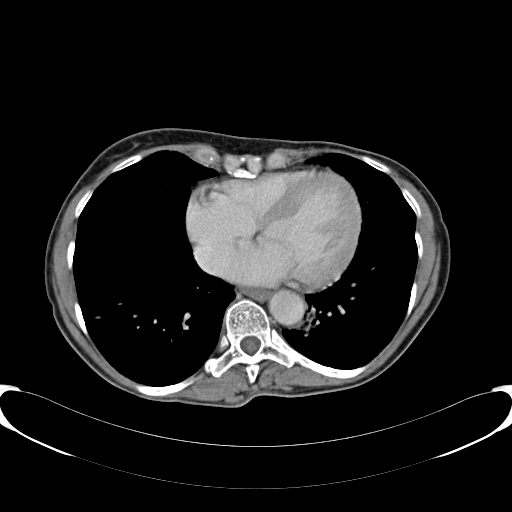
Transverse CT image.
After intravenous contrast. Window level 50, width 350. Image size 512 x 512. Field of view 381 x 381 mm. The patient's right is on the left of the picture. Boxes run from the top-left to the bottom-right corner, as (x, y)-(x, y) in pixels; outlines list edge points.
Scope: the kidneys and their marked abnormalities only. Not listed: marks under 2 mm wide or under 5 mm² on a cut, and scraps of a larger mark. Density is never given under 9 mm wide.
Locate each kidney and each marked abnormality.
The slice lies above the level of the kidneys, by about 7 cm; no kidney tissue is cut.